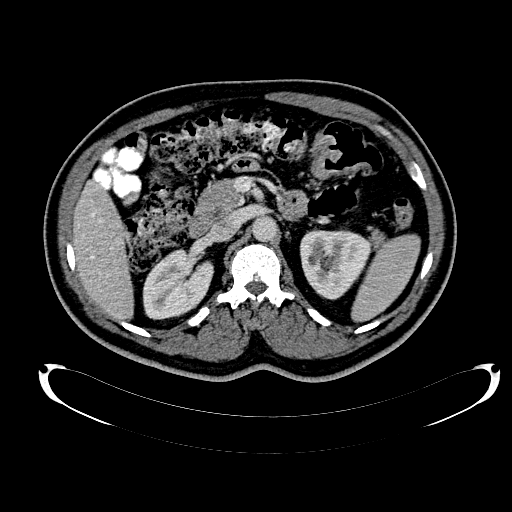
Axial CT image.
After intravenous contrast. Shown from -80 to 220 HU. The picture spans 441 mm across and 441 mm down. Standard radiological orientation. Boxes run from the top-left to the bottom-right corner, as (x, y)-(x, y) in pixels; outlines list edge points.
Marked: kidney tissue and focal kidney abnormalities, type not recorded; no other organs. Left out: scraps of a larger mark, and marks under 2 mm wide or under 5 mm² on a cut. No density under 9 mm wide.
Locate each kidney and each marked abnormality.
Right kidney tissue: (142, 249)-(215, 321), cut through its mid portion. Left kidney (298, 229)-(372, 300), at the level of its upper pole.
[{"finding": "focal lesion", "kidney": "left", "site": "medial part", "size": "9 x 7 mm", "location": "(307, 255)-(318, 267)"}]
The right kidney shows no marked focal lesion here.